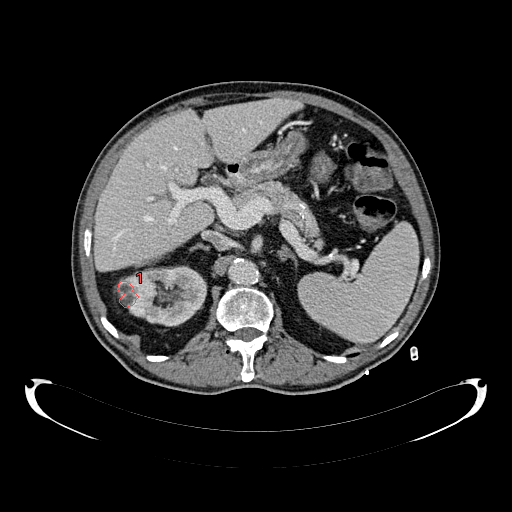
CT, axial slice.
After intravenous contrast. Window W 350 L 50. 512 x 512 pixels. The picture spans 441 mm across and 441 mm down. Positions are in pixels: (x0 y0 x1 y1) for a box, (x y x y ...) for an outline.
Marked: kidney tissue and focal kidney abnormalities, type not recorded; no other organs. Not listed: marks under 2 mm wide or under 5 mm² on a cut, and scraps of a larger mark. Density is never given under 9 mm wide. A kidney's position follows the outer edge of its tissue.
Right kidney tissue: outline (169 267 188 267 202 275 207 284 207 294 202 307 192 317 182 324 178 326 164 326 158 323 146 322 142 317 136 317 126 306 132 304 137 298 131 292 132 288 126 283 122 283 120 285 120 291 126 294 123 299 118 298 116 286 120 279 123 277 136 272 160 270). The left kidney is not seen on this cut.
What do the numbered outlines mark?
1. 20 x 14 mm lesion of the right kidney, lateral part, attenuation near 10 HU, hypodense to the adjacent parenchyma (120 HU).